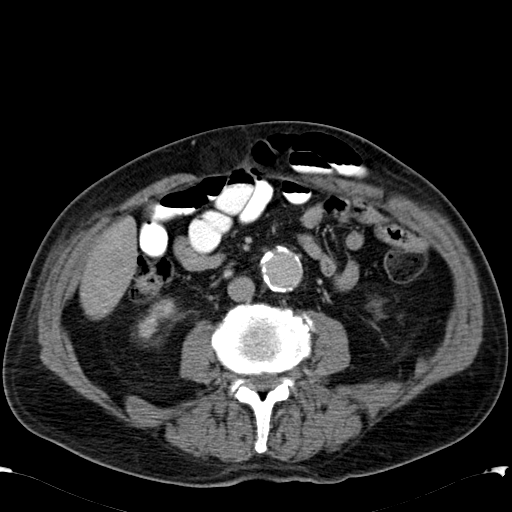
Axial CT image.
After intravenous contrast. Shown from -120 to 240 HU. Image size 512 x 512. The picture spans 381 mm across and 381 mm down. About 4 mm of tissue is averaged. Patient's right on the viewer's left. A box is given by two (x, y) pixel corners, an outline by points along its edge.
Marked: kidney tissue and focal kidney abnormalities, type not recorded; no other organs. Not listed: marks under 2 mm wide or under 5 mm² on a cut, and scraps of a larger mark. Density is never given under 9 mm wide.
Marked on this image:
Right kidney tissue: outline (166, 299) (170, 299) (173, 302) (173, 313) (172, 315) (169, 318) (162, 318) (161, 317) (159, 318) (157, 320) (158, 321) (157, 328) (154, 334) (151, 337) (143, 337) (140, 333) (140, 325) (153, 310) (153, 304), cut through its lower pole. This cut lies at the very end of the left kidney.
No focal abnormality is marked in the right kidney on this image.